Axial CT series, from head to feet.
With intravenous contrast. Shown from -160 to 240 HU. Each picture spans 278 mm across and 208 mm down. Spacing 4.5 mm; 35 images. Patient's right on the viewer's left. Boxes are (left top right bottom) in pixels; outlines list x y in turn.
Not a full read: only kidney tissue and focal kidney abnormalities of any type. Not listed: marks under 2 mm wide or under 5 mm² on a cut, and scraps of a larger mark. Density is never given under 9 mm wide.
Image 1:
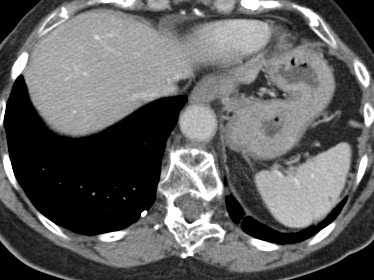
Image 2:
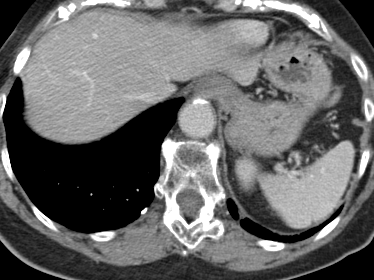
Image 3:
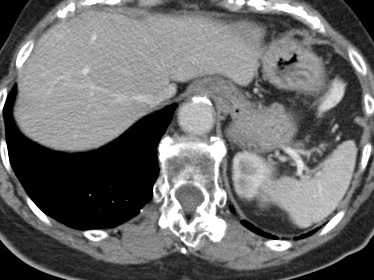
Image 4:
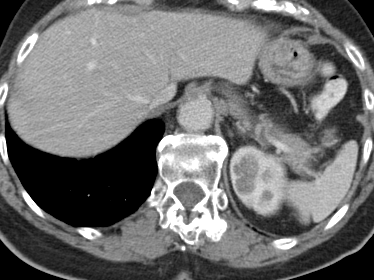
Left kidney: first seen on image 2. Image 4: left kidney (228 146 288 217). 8 by 7 mm focal lesion of the left kidney, posterolateral upper pole, on image 4 at (261 190 274 202).
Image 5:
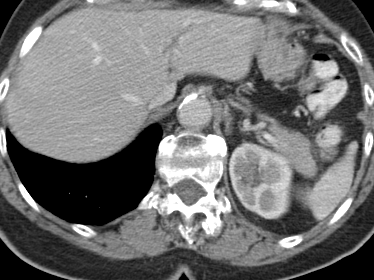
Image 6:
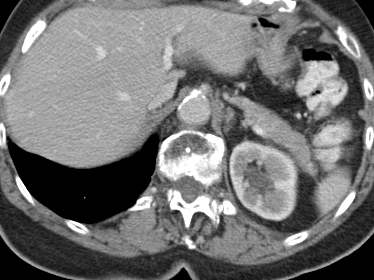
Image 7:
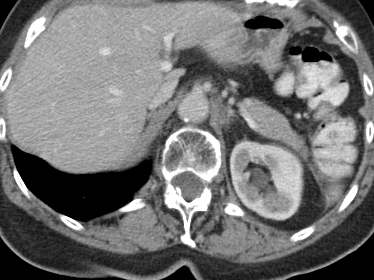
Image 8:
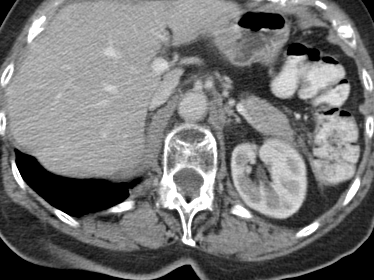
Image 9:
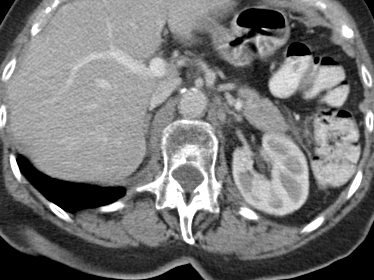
Image 8: left kidney (229 137 308 221).
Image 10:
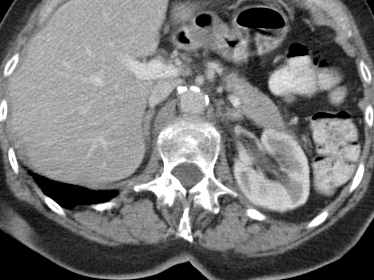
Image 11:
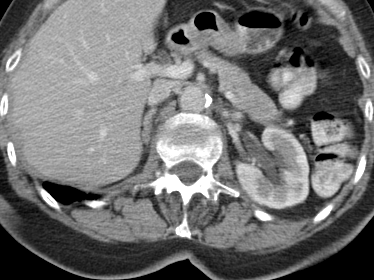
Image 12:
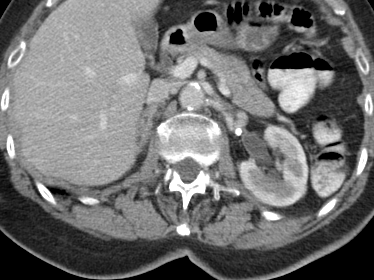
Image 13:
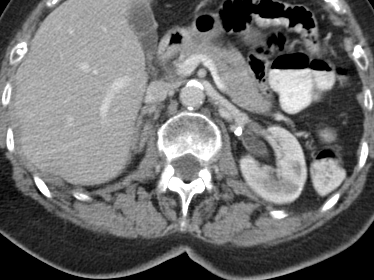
Image 12: left kidney (238 124 311 208). No focal lesion is marked on images 10 to 13.
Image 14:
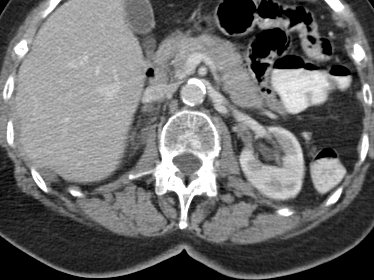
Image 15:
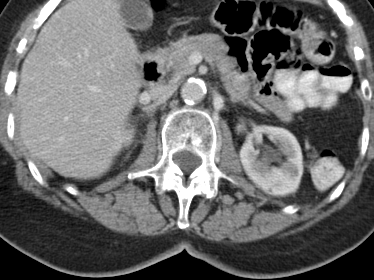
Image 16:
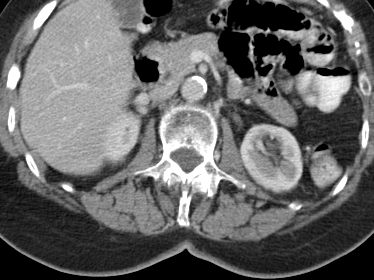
Right kidney: first seen on image 15. On image 16, right kidney (104 112 141 163) and left kidney (239 122 305 192). Focal lesion of the left kidney, seen on image 15, (268 187 273 193); smaller than 5 mm in this plane.
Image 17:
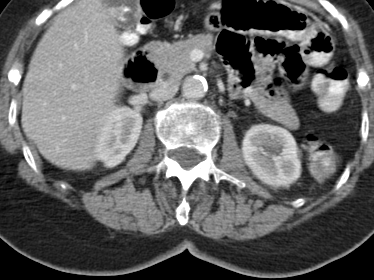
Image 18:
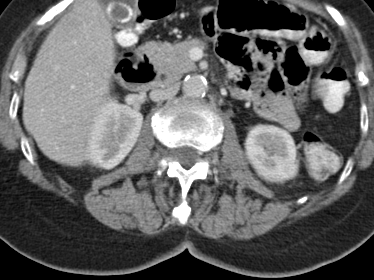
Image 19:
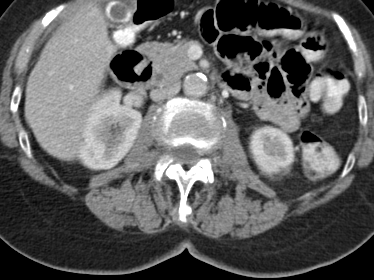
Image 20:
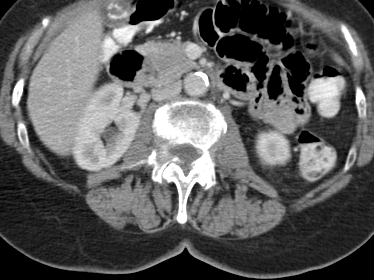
On image 18, right kidney (86 99 145 170) and left kidney (244 122 301 182).
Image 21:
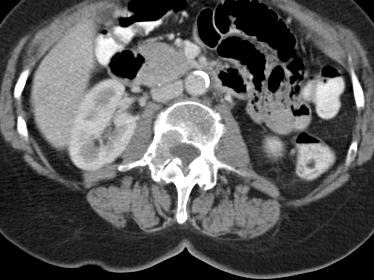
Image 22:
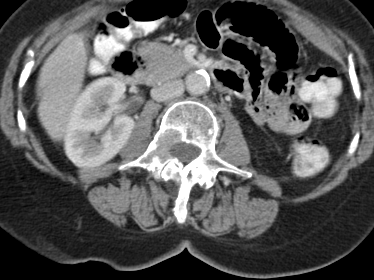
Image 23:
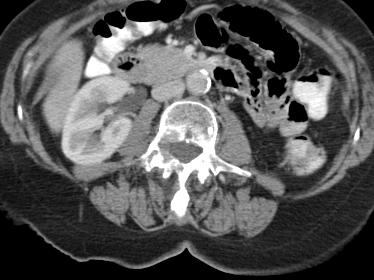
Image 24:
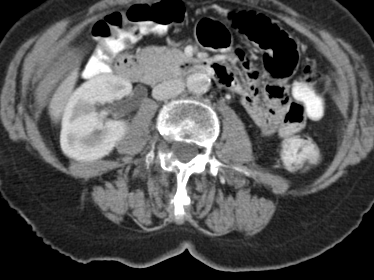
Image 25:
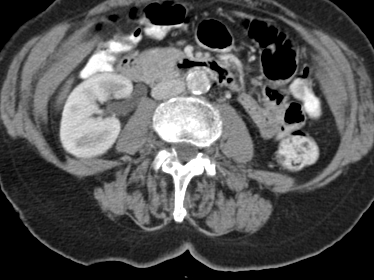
On image 21, right kidney (68 78 139 172) and left kidney (264 136 285 159). Images 21 to 25: no focal lesion recorded. Left kidney: last seen on image 21.
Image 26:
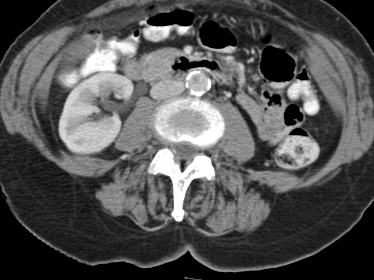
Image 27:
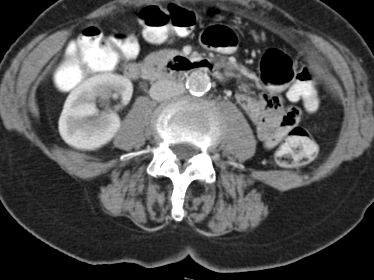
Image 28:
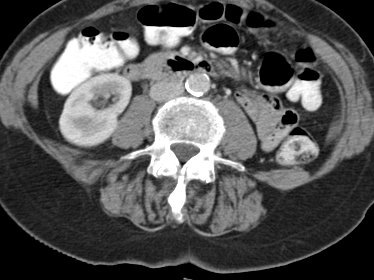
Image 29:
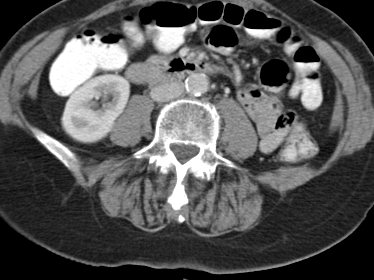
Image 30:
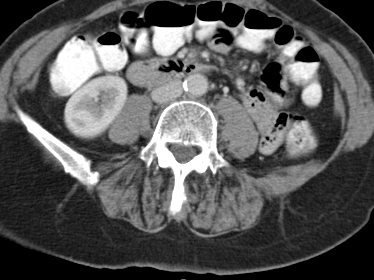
Image 26: right kidney (56 70 135 155). No focal lesion is marked on images 26 to 30.
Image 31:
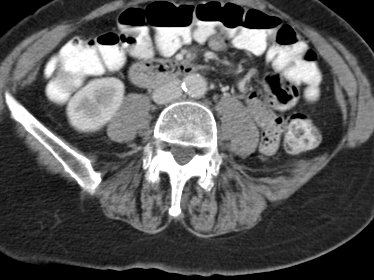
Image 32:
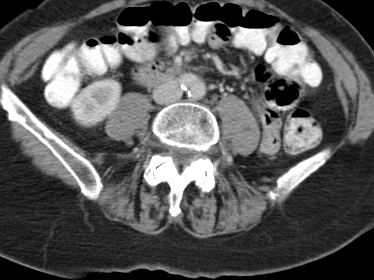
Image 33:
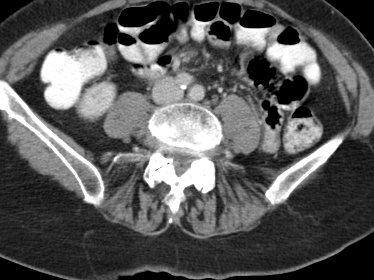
On image 32, right kidney (70 78 122 127). No focal lesion is marked on images 31 to 33.
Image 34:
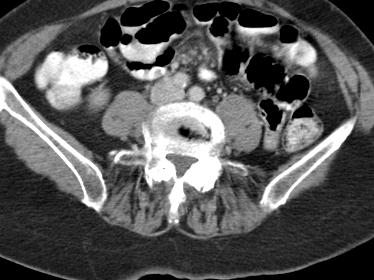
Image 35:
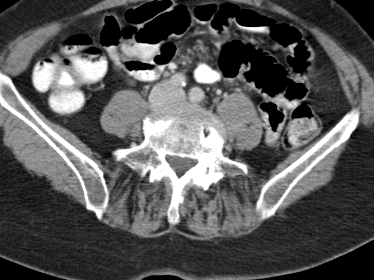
Image 34: right kidney (88 88 110 109). No focal lesion is marked on images 34 to 35. The right kidney ends on image 34.
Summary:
Right kidney: about 10 cm long, about 130 mL of kidney tissue.
Left kidney: about 9.5 cm long, about 130 mL of kidney tissue, two marked focal lesions.